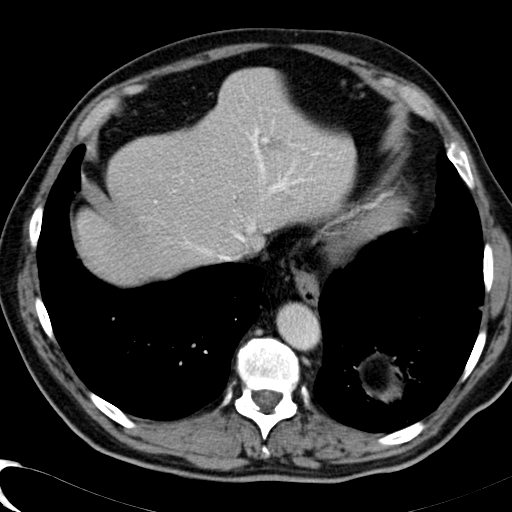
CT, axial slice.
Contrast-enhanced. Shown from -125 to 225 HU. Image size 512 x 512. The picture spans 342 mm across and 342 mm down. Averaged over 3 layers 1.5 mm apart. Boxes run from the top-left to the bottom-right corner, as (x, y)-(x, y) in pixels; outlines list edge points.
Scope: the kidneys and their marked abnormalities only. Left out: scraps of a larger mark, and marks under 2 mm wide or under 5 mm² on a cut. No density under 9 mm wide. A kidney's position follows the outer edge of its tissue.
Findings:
The slice lies above the level of the kidneys, by roughly 6 cm; no kidney tissue is cut.